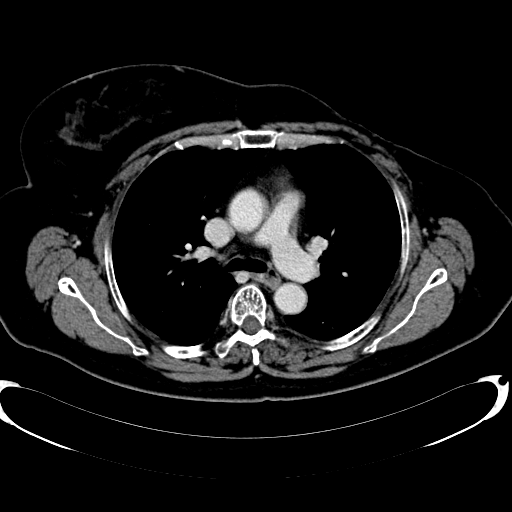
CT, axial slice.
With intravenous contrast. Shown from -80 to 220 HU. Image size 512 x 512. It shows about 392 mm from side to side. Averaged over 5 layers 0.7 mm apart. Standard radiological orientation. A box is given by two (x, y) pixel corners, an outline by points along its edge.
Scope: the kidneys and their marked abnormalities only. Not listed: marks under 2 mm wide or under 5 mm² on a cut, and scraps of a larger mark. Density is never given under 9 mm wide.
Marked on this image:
No kidney is on this slice, which lies roughly 15 cm above the level of the kidneys.